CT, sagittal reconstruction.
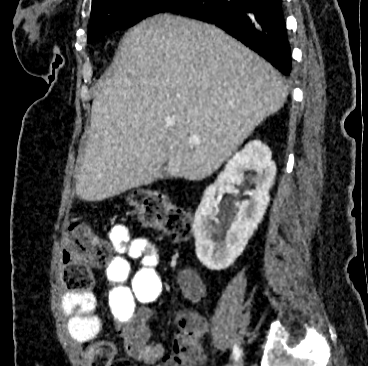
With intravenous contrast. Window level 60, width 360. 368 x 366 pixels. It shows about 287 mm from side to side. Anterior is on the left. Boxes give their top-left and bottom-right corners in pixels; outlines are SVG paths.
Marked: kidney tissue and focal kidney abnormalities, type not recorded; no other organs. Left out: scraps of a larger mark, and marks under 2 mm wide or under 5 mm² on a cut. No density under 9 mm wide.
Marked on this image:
Right kidney x1=191 y1=137 x2=278 y2=272.
No focal abnormality is marked in the right kidney on this image.